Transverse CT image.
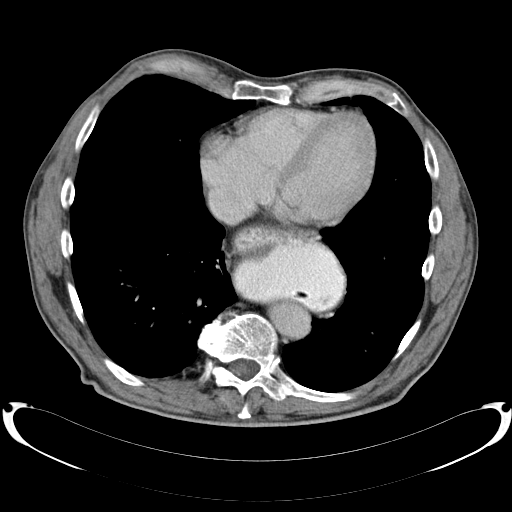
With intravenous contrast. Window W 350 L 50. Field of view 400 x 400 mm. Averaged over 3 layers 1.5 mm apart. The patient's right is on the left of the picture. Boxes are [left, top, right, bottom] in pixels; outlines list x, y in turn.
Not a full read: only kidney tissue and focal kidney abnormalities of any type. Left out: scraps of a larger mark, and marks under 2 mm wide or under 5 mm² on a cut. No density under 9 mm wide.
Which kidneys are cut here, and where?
This slice is roughly 3 cm above the level of the kidneys and shows no kidney.
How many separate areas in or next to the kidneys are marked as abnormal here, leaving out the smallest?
None.